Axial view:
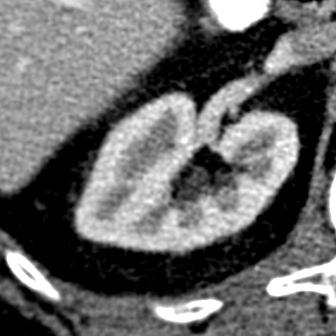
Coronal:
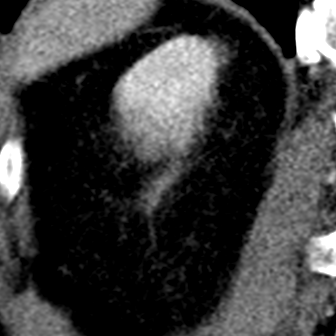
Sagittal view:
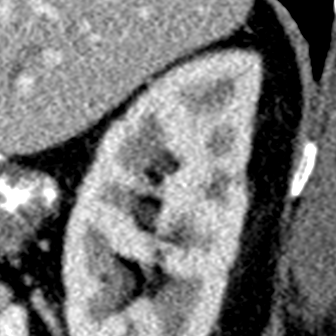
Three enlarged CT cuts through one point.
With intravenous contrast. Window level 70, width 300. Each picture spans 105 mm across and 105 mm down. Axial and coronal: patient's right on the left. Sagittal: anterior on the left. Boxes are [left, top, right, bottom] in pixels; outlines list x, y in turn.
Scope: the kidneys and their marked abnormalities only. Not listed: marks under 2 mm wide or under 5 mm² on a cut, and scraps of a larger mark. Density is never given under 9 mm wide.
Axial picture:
Right kidney tissue: outline [171, 94, 183, 94, 190, 101, 194, 111, 193, 129, 195, 132, 195, 141, 191, 154, 177, 174, 171, 189, 170, 196, 173, 200, 192, 199, 215, 189, 223, 188, 231, 183, 234, 176, 243, 168, 235, 159, 228, 158, 219, 150, 219, 140, 228, 126, 237, 124, 242, 117, 253, 113, 274, 113, 285, 118, 293, 125, 298, 137, 298, 149, 291, 171, 268, 204, 252, 222, 229, 236, 219, 238, 197, 248, 190, 250, 142, 250, 139, 248, 125, 248, 114, 243, 104, 243, 95, 239, 84, 238, 86, 235, 82, 231, 79, 233, 79, 204, 86, 196, 96, 167, 110, 139, 138, 111, 160, 100, 166, 99].
No abnormality is recorded in the right kidney on this cut.
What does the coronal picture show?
Right kidney tissue: outline [185, 36, 193, 37, 209, 45, 218, 53, 213, 70, 212, 96, 201, 119, 200, 128, 190, 142, 185, 144, 142, 143, 139, 134, 131, 127, 129, 115, 117, 106, 117, 100, 121, 92, 121, 83, 132, 69, 152, 53, 166, 43].
No focal abnormality is marked in the right kidney on this image.
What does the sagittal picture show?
Right kidney tissue: outline [227, 53, 247, 53, 255, 56, 258, 61, 260, 76, 258, 95, 251, 118, 251, 138, 248, 155, 243, 165, 243, 184, 247, 191, 248, 202, 243, 212, 243, 223, 239, 230, 238, 243, 234, 248, 234, 258, 223, 285, 219, 306, 213, 323, 205, 335, 73, 335, 67, 309, 69, 294, 64, 271, 64, 260, 67, 254, 66, 240, 71, 220, 80, 202, 81, 191, 97, 164, 99, 150, 103, 141, 115, 126, 125, 120, 136, 99, 145, 95, 155, 83, 171, 72, 197, 59] (cut off by the picture's edge).
No focal abnormality is marked in the right kidney on this image.